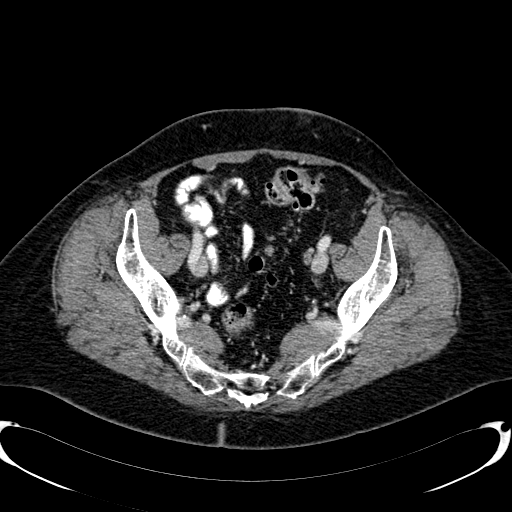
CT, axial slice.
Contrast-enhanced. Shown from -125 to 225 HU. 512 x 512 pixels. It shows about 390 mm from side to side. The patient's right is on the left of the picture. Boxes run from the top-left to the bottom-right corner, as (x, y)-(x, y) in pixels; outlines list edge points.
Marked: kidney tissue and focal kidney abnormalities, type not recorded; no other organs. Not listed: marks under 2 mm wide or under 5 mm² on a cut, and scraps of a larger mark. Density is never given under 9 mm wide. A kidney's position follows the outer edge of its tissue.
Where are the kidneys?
The slice lies below the level of the kidney, by roughly 11 cm; no kidney tissue is cut.
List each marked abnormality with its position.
None.